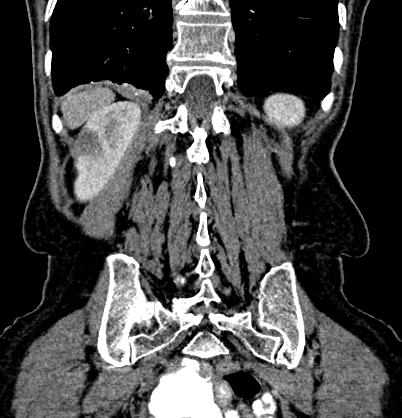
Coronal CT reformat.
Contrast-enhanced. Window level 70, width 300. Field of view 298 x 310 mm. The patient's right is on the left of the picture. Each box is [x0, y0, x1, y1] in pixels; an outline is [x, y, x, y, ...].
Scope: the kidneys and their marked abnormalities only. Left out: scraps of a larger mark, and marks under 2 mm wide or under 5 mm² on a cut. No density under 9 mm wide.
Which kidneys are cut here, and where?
Right kidney tissue: outline [118, 101, 129, 101, 131, 103, 133, 101, 139, 101, 141, 109, 143, 111, 143, 121, 141, 123, 139, 134, 133, 144, 131, 154, 123, 160, 116, 174, 105, 186, 103, 191, 98, 196, 97, 200, 93, 203, 79, 203, 75, 199, 73, 157, 81, 155, 100, 156, 103, 154, 100, 137, 95, 131, 86, 129, 85, 125, 99, 110]. Left kidney tissue: [261, 92, 307, 131].
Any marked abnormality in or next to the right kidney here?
Yes. Abnormality of the right kidney, lateral middle third, 26 x 25 mm, outline [82, 128, 86, 128, 90, 130, 95, 130, 100, 135, 100, 141, 102, 144, 103, 155, 101, 156, 84, 156, 82, 155, 79, 157, 70, 156, 72, 153, 70, 145, 73, 143, 76, 135, 80, 132, 80, 130]; mean about 55 HU, lower than the kidney tissue beside it (about 125 HU).
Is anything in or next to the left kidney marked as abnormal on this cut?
No. The left kidney shows no marked abnormality here.